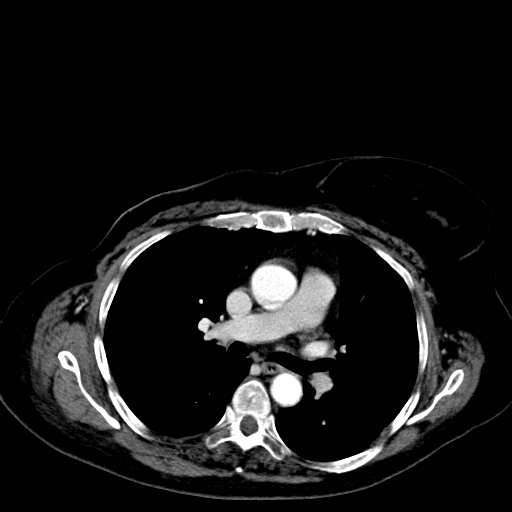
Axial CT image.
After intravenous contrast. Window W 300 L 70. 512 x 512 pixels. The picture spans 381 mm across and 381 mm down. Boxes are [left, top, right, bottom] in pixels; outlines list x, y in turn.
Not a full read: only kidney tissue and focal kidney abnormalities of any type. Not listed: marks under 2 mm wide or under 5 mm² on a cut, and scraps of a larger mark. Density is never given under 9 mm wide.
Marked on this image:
This slice is about 12 cm above the level of the kidneys and shows no kidney.